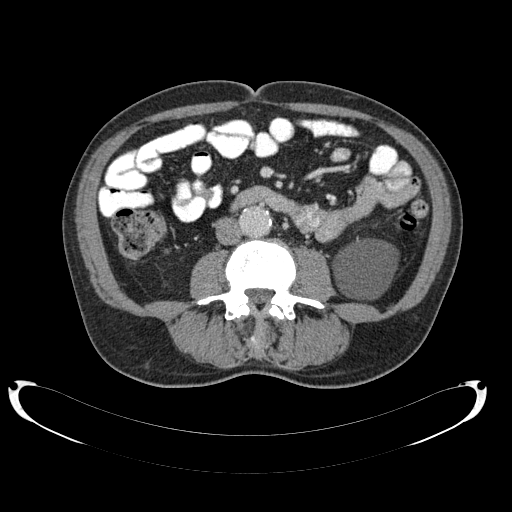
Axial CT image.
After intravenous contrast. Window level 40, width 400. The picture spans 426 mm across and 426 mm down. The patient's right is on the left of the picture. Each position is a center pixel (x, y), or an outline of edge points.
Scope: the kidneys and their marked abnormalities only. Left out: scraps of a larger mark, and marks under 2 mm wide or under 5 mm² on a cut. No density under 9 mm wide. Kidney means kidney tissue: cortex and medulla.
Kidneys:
No right kidney on this image. On the left, this cut meets only the abnormality; it joins the kidney tissue on other slices.
| Finding | Site and notes | Size | Density | Location |
|---|---|---|---|---|
| abnormality, left kidney | - | 58 mm | average density 5 HU, near water density | outline (361, 238) (379, 238) (384, 240) (392, 245) (399, 254) (398, 267) (393, 278) (392, 284) (382, 296) (372, 301) (359, 301) (346, 296) (339, 290) (333, 276) (333, 262) (336, 255) (344, 246) (352, 241) |